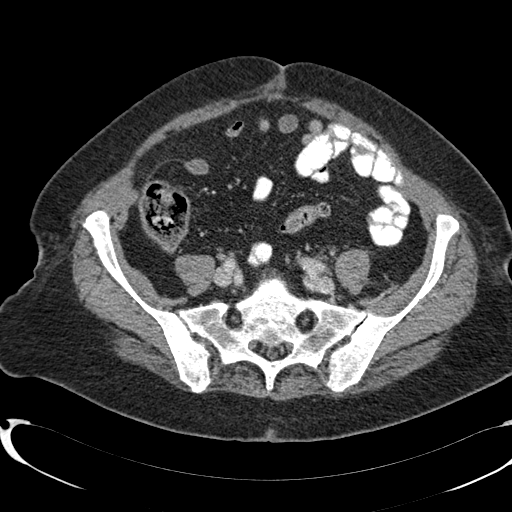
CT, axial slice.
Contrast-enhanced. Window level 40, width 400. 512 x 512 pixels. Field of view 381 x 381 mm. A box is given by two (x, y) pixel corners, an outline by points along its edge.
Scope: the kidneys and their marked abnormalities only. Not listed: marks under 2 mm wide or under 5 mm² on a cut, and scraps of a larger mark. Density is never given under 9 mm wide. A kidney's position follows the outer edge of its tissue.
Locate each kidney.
No kidney is on this slice, which lies roughly 5 cm below the level of the kidneys.
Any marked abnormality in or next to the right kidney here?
No.
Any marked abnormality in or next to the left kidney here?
No.